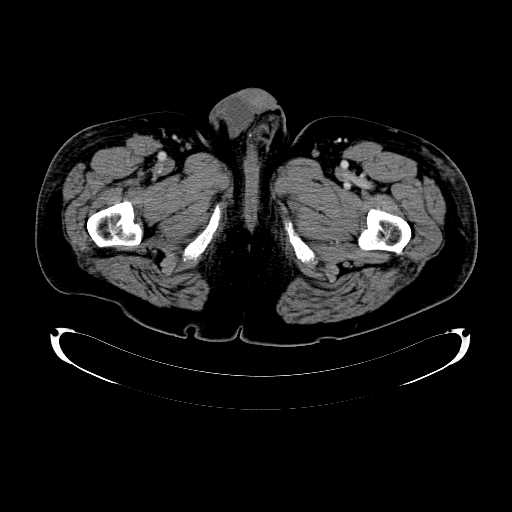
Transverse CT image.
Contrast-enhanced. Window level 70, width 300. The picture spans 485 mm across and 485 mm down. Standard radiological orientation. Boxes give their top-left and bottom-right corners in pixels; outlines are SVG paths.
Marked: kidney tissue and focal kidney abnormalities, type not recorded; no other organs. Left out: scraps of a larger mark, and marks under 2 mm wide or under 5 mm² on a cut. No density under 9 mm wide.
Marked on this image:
The slice lies below the level of the kidneys, by roughly 23 cm; no kidney tissue is cut.